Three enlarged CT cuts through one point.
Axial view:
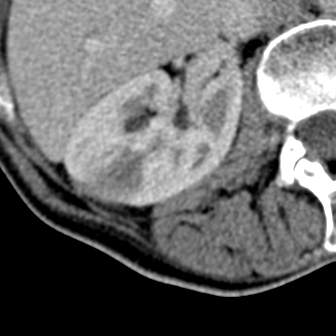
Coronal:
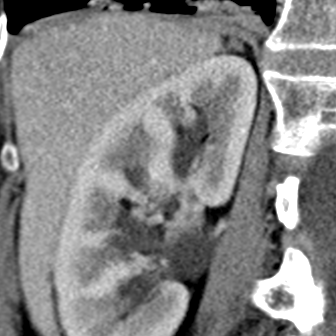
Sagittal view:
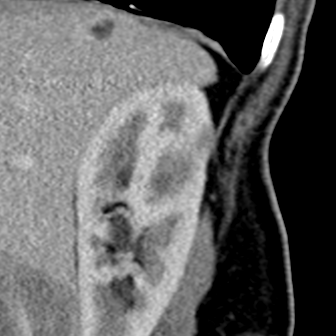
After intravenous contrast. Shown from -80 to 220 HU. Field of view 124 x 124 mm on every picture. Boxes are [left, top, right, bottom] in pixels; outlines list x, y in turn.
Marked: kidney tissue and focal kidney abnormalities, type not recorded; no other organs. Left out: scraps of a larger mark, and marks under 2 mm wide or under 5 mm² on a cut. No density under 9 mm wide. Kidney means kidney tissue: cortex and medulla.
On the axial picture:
Right kidney tissue: outline [209, 67, 215, 67, 219, 70, 233, 68, 239, 70, 244, 79, 244, 101, 241, 106, 241, 114, 237, 123, 235, 137, 231, 141, 229, 150, 225, 155, 220, 168, 203, 185, 195, 191, 184, 192, 167, 201, 149, 205, 123, 205, 120, 201, 136, 193, 142, 187, 144, 174, 142, 160, 133, 151, 123, 153, 115, 158, 95, 176, 93, 181, 71, 181, 67, 176, 66, 149, 68, 142, 73, 135, 76, 125, 81, 121, 82, 117, 104, 95, 111, 92, 121, 84, 132, 82, 135, 78, 143, 74, 165, 74, 174, 82, 179, 90, 174, 123, 179, 129, 187, 129, 189, 126, 189, 113, 188, 105, 184, 99, 187, 96, 192, 83, 202, 76], at the level of its mid portion.
| Finding | Site and notes | Size | Density | Location |
|---|---|---|---|---|
| lesion, right kidney | posterolateral part | 27 x 16 mm | average density 65 HU, hypodense to the adjacent parenchyma (130 HU) | outline [128, 151, 137, 153, 142, 159, 144, 166, 142, 188, 137, 193, 122, 201, 114, 201, 103, 197, 84, 197, 72, 187, 72, 183, 75, 180, 92, 181, 95, 175, 106, 164, 122, 153] |
| lesion, right kidney | lateral part | 8 x 5 mm | - | [123, 116, 148, 135] |
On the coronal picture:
Right kidney tissue: outline [229, 56, 244, 60, 257, 77, 257, 104, 253, 115, 253, 122, 249, 127, 246, 146, 232, 191, 227, 198, 210, 209, 195, 210, 191, 205, 188, 173, 198, 154, 205, 145, 208, 137, 207, 124, 204, 116, 202, 114, 198, 117, 196, 122, 189, 125, 180, 125, 177, 128, 176, 147, 174, 153, 174, 167, 176, 172, 175, 204, 172, 211, 170, 226, 162, 228, 139, 225, 134, 230, 131, 241, 125, 246, 132, 257, 148, 258, 151, 262, 148, 268, 135, 276, 126, 285, 123, 290, 127, 294, 141, 294, 153, 282, 166, 276, 176, 278, 187, 289, 189, 296, 188, 305, 175, 333, 173, 335, 69, 335, 60, 316, 58, 264, 72, 202, 75, 181, 90, 143, 108, 121, 124, 106, 132, 102, 139, 94, 149, 87, 173, 77, 191, 66, 203, 63, 210, 59].
| Finding | Site and notes | Size | Density | Location |
|---|---|---|---|---|
| lesion, right kidney | mid portion | 8 x 6 mm | - | [123, 166, 148, 184] |
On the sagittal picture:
Right kidney tissue: outline [159, 85, 190, 85, 199, 90, 208, 101, 213, 126, 205, 128, 194, 139, 199, 151, 193, 152, 186, 148, 182, 148, 165, 153, 159, 158, 157, 166, 153, 170, 152, 175, 159, 180, 159, 193, 162, 197, 164, 197, 168, 191, 173, 195, 176, 194, 186, 180, 194, 174, 196, 170, 195, 164, 199, 160, 208, 160, 203, 185, 203, 200, 199, 211, 191, 252, 186, 266, 180, 276, 177, 290, 150, 335, 82, 335, 82, 293, 78, 277, 78, 181, 79, 167, 83, 152, 91, 135, 110, 110, 130, 95].
| Finding | Site and notes | Size | Density | Location |
|---|---|---|---|---|
| lesion, right kidney | mid portion | 6 x 5 mm | - | [116, 166, 136, 184] |
| lesion, right kidney | posterior part | 32 x 15 mm | - | outline [206, 127, 213, 128, 215, 131, 215, 138, 209, 151, 209, 157, 196, 164, 195, 174, 187, 180, 176, 195, 168, 192, 163, 198, 159, 195, 159, 182, 156, 178, 152, 177, 152, 171, 157, 164, 159, 156, 166, 152, 184, 147, 196, 151, 198, 149, 193, 142, 193, 138] |
Axial [123, 116, 148, 135], coronal [123, 166, 148, 184] and sagittal [116, 166, 136, 184] show the same lesion: right kidney, lateral mid portion, transverse 8 mm, AP 6 mm, craniocaudal 5 mm.